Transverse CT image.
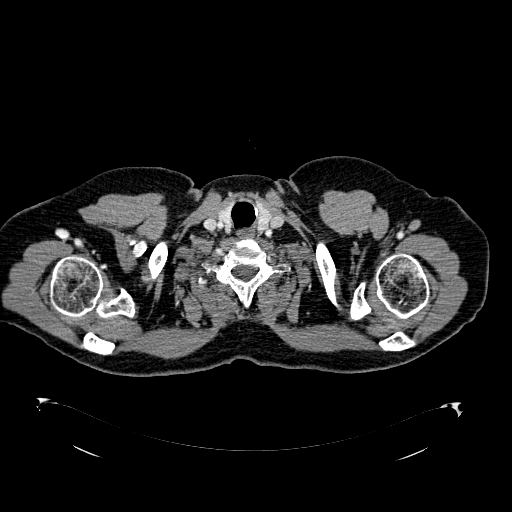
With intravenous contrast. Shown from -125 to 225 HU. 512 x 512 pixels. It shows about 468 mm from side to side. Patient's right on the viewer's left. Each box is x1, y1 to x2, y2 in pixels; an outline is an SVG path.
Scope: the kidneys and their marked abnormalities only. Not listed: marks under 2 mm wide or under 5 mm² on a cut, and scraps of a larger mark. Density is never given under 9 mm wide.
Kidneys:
The slice lies above the level of the kidneys, by about 28 cm; no kidney tissue is cut.